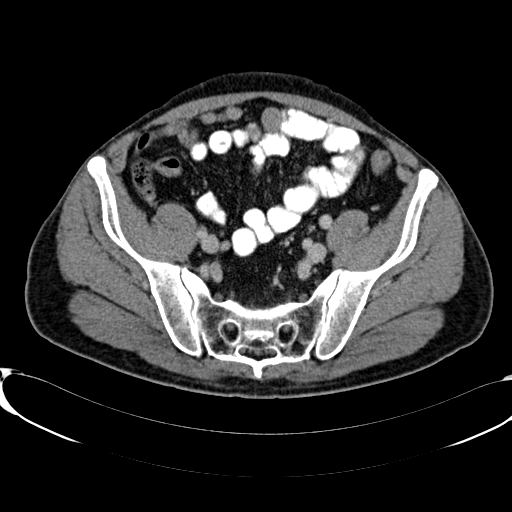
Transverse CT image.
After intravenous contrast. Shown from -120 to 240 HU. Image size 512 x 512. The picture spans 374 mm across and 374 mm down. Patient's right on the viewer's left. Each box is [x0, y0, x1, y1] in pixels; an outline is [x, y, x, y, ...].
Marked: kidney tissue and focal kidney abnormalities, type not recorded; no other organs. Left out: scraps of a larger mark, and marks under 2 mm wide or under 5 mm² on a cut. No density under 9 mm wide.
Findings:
No kidney is on this slice, which lies roughly 11 cm below the level of the kidneys.